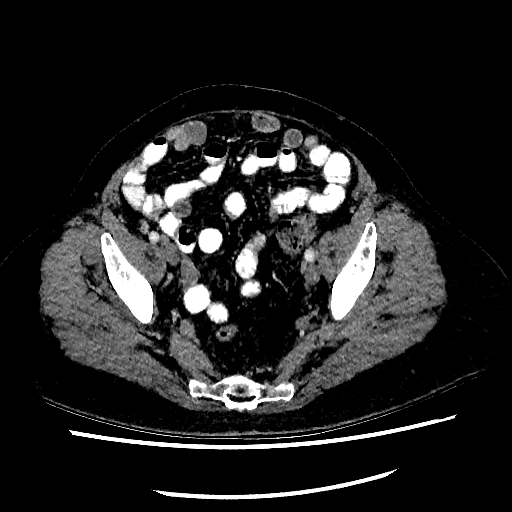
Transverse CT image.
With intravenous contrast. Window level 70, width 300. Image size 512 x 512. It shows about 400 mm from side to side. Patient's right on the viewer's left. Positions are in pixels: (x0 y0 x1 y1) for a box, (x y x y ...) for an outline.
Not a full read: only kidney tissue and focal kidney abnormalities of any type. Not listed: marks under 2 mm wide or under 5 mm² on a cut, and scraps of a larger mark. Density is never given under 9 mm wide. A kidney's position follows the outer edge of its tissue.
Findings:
No kidney is on this slice, which lies about 9 cm below the level of the kidneys.